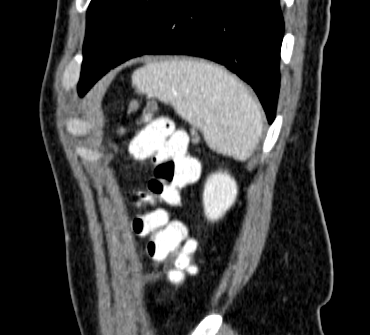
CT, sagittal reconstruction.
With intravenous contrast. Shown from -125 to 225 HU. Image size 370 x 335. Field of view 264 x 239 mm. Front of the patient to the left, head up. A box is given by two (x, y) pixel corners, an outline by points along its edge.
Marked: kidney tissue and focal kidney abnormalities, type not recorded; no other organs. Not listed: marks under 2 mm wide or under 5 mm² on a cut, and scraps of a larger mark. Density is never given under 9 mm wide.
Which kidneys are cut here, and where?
The left renal parenchyma is at (201, 171)-(240, 223).
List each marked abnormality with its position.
No focal abnormality is marked in the left kidney on this image.